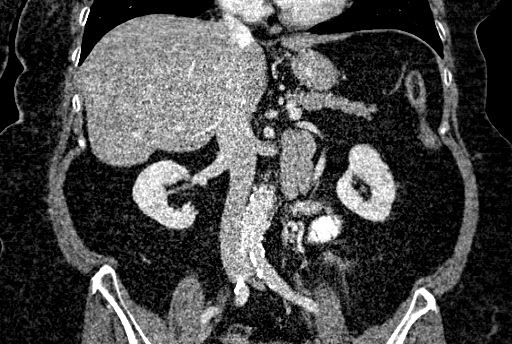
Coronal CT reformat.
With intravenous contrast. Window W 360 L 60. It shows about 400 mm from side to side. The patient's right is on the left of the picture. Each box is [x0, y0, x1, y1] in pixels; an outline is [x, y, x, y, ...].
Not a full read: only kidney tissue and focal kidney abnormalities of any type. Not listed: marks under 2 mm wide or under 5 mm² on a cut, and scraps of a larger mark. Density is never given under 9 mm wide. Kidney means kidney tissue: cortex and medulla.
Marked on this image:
Right kidney tissue: [130, 158, 197, 231]. Left kidney tissue: [335, 143, 398, 224].
No lesion is recorded in either kidney on this cut.